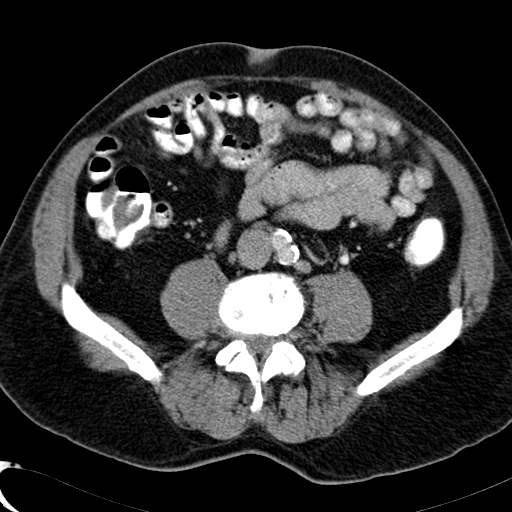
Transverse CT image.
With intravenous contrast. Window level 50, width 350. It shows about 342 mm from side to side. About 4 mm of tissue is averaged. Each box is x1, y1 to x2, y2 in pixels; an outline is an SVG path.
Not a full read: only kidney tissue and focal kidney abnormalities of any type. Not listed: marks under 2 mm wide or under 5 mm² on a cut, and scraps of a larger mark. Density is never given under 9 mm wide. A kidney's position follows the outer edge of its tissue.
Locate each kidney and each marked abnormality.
This slice is less than 3 cm below the level of the kidneys and shows no kidney.